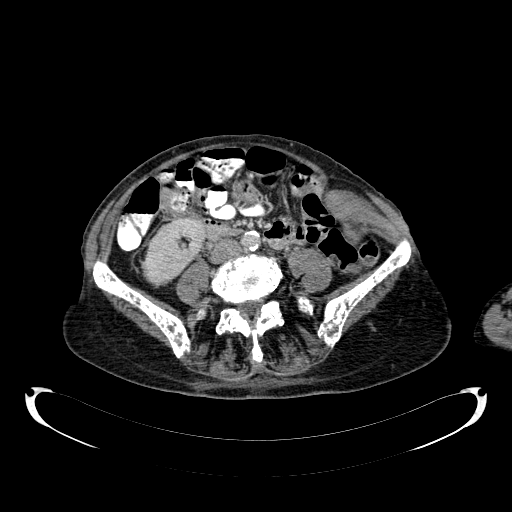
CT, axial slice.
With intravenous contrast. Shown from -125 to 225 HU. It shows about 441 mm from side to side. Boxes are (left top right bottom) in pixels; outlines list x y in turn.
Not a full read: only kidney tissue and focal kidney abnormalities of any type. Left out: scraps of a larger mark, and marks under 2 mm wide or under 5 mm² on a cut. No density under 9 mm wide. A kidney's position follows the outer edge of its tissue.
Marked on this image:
Right kidney tissue: outline (181 218 197 219 203 224 205 229 205 238 202 243 201 250 195 256 196 256 194 260 178 276 165 284 153 285 147 281 143 275 143 261 146 259 148 245 162 225). The left kidney is not seen on this cut.
No focal abnormality is marked in the right kidney on this image.